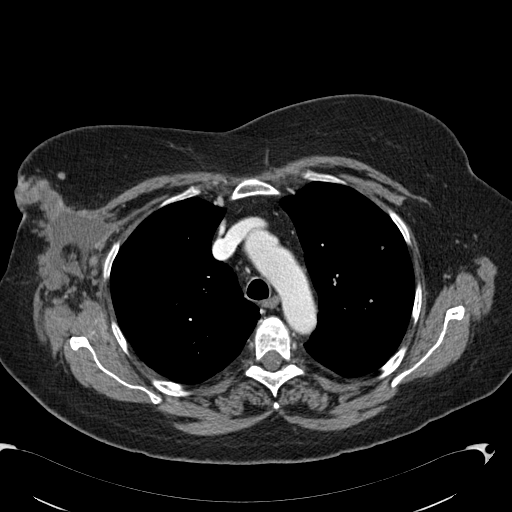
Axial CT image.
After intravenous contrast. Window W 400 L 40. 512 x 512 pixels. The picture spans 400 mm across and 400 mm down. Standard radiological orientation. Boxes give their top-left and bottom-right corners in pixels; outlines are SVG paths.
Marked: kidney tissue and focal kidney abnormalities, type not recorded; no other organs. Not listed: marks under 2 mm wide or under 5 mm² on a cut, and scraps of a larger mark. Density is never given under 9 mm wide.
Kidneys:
This slice is roughly 18 cm above the level of the kidneys and shows no kidney.